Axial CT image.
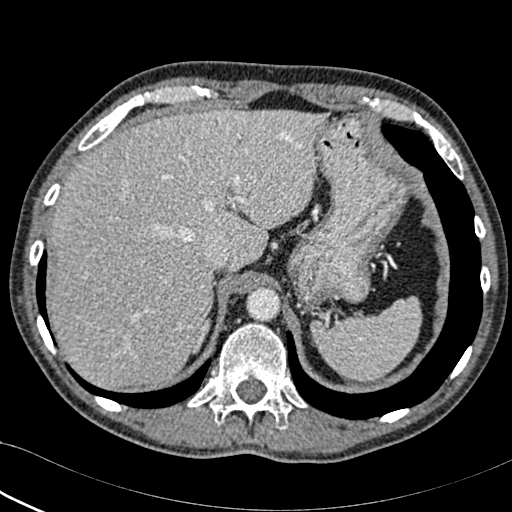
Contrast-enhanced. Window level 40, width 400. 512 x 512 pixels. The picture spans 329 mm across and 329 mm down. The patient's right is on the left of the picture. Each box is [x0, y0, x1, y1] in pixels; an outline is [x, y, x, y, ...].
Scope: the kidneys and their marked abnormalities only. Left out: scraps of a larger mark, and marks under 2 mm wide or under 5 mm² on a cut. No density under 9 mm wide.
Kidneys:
This slice is less than 3 cm above the level of the kidney and shows no kidney.